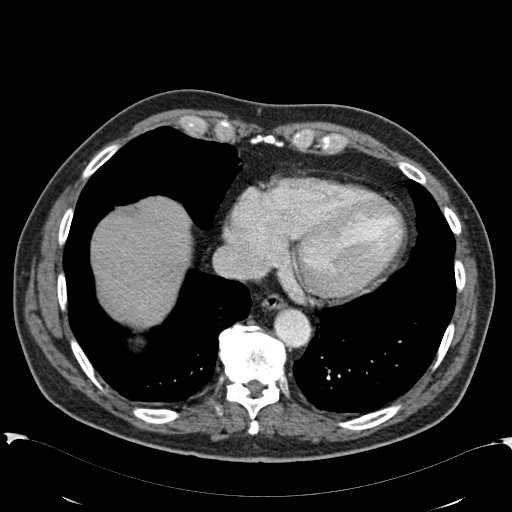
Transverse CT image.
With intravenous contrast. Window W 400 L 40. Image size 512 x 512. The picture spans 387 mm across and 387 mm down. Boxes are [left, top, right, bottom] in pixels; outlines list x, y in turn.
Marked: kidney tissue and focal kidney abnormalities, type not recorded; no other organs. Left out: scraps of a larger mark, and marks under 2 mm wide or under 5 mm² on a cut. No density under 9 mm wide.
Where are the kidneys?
This slice is about 5 cm above the level of the kidneys and shows no kidney.
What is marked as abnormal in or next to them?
None.